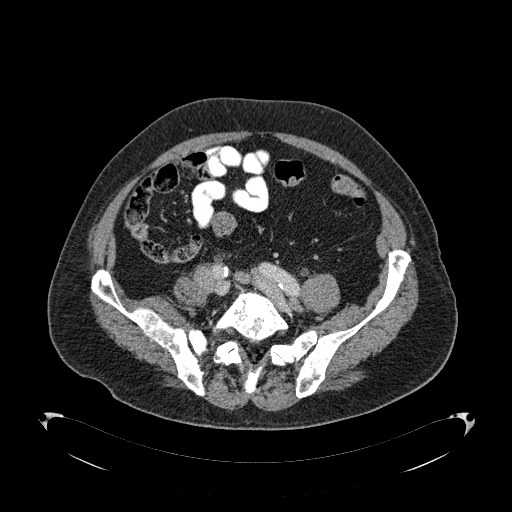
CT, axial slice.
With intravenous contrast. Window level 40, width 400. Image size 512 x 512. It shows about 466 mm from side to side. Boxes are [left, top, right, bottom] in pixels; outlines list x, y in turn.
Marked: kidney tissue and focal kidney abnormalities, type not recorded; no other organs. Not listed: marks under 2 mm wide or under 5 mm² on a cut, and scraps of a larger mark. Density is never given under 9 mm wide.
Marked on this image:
No kidney is on this slice, which lies about 9 cm below the level of the kidneys.